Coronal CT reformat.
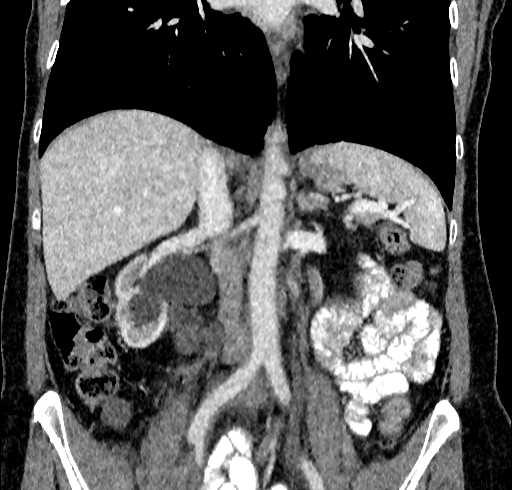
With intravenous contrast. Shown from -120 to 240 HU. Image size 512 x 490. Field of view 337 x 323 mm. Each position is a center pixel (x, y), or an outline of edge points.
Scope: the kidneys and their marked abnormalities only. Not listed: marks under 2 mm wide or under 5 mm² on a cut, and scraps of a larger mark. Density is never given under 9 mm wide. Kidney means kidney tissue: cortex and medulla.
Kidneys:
Right kidney tissue: outline (140, 255) (146, 255) (147, 259) (153, 262) (153, 266) (150, 268) (143, 288) (136, 297) (137, 309) (135, 311) (137, 312) (137, 315) (141, 319) (138, 319) (136, 320) (142, 323) (149, 322) (156, 315) (157, 312) (156, 309) (154, 307) (151, 307) (150, 304) (159, 304) (162, 301) (169, 302) (169, 316) (167, 319) (166, 327) (160, 337) (150, 346) (135, 349) (126, 343) (122, 334) (122, 328) (117, 319) (119, 298) (115, 292) (115, 283) (122, 270) (132, 260). No left kidney on this image.
No focal abnormality is marked in the right kidney on this image.